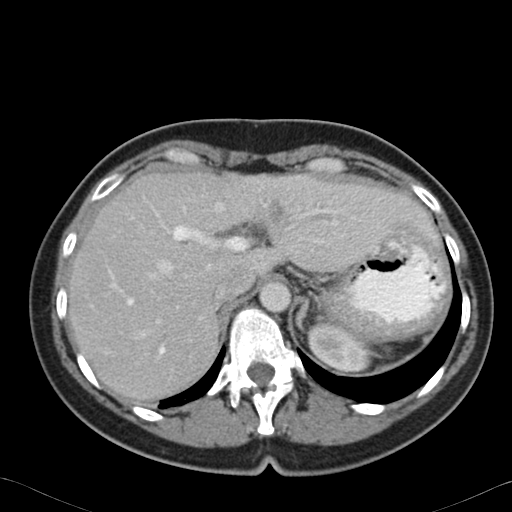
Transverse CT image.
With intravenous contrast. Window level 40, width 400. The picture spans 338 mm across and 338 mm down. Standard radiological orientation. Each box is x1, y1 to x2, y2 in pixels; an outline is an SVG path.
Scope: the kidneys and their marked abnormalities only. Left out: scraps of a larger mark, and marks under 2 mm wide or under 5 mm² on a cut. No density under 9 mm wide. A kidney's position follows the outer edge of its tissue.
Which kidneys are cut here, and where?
The right kidney is not seen on this cut. Left kidney tissue: outline M319 326L335 327L358 339L368 350V368L363 371H344L333 368L320 360L312 352L310 347V331L313 328Z; the slice crosses its upper pole.
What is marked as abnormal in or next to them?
No abnormality is recorded in the left kidney on this cut.